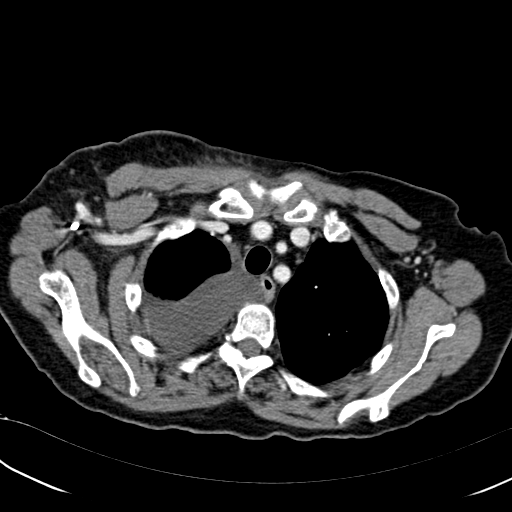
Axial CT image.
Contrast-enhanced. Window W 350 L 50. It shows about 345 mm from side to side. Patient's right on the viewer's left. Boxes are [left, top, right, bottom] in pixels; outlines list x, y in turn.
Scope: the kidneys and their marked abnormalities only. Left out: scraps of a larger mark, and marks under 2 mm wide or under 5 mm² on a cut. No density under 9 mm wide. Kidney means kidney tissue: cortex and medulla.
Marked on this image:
The slice lies above the level of the kidney, by roughly 21 cm; no kidney tissue is cut.